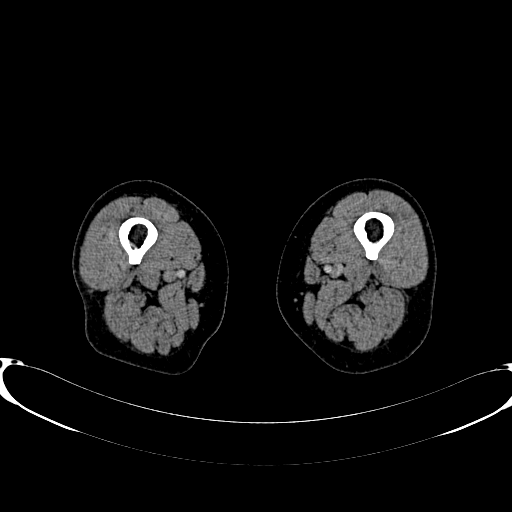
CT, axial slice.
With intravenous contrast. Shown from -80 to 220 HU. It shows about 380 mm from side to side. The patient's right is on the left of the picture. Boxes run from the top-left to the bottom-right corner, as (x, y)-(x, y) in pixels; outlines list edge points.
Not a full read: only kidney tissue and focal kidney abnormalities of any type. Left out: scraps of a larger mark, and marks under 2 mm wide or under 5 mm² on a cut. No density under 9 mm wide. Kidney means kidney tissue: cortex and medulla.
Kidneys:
No kidney is on this slice, which lies roughly 39 cm below the level of the kidneys.